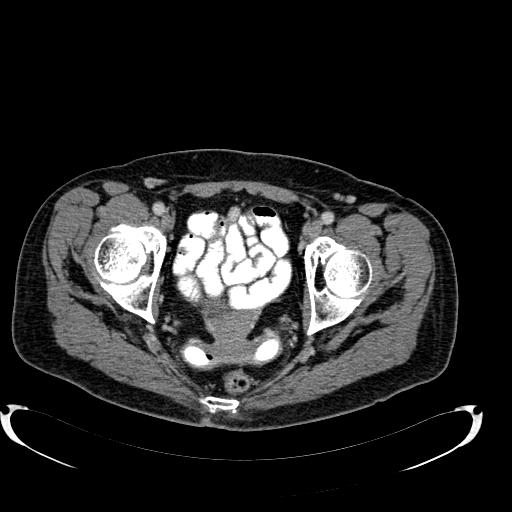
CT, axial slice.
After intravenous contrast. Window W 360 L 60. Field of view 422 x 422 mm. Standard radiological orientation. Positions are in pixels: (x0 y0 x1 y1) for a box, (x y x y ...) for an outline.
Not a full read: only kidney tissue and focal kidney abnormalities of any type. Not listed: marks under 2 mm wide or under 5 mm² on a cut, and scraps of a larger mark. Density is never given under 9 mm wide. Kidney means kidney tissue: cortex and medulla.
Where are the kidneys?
This slice is roughly 17 cm below the level of the kidneys and shows no kidney.
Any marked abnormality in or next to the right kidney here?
No.
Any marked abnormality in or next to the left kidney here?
No.